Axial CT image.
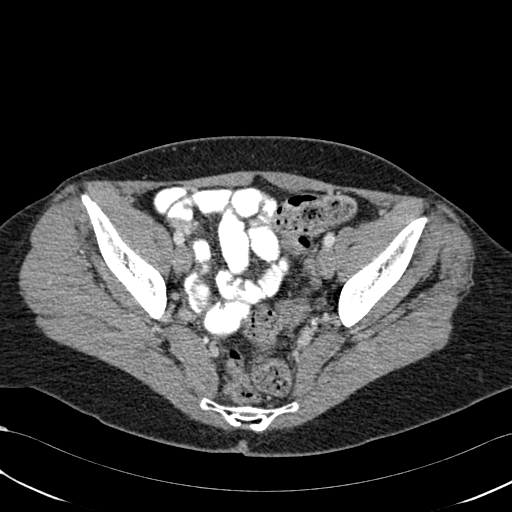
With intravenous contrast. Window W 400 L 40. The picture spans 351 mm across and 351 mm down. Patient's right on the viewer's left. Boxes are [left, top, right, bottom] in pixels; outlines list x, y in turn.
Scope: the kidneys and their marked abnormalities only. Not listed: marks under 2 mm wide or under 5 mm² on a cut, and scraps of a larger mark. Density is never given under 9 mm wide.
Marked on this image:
The slice lies below the level of the kidneys, by about 12 cm; no kidney tissue is cut.